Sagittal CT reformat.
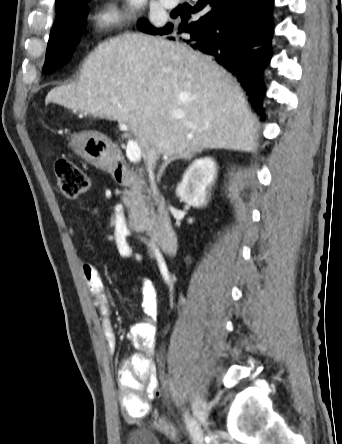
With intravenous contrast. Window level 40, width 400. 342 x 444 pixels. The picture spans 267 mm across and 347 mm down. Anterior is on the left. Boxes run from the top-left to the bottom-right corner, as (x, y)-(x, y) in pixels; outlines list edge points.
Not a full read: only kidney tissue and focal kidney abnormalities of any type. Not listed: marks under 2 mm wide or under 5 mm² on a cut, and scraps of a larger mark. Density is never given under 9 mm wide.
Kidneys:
The right renal parenchyma is at (174, 155)-(220, 209).
No lesion is recorded in the right kidney on this cut.